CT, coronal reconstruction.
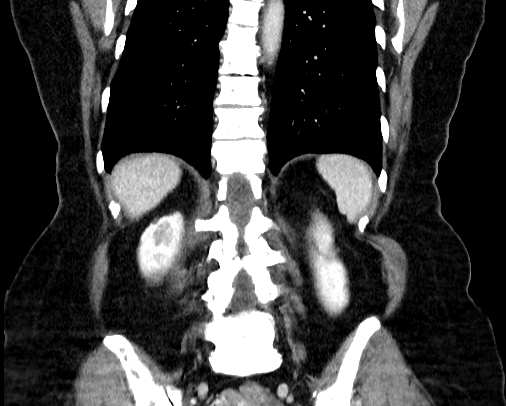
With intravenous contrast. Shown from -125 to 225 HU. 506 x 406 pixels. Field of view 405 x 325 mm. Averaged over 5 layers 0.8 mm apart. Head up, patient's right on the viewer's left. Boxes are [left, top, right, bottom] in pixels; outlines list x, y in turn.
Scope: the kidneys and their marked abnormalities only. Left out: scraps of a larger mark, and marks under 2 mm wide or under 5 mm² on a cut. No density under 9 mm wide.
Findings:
Right kidney [135, 211, 185, 278]. The left renal parenchyma is at [309, 216, 349, 314].
Abnormality of the right kidney, lateral upper pole, 0.7 x 0.5 cm, at [151, 216, 161, 226].
No abnormality is recorded in the left kidney on this cut.